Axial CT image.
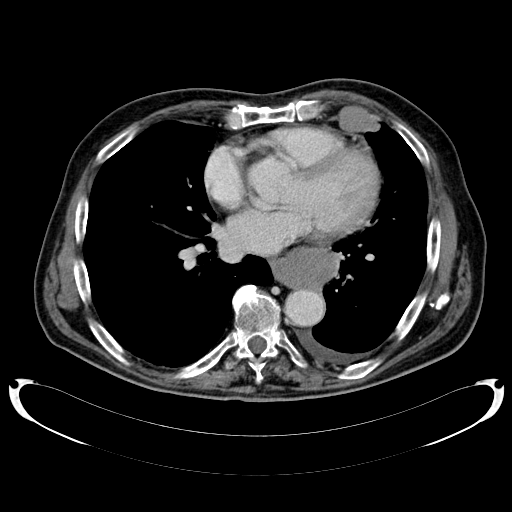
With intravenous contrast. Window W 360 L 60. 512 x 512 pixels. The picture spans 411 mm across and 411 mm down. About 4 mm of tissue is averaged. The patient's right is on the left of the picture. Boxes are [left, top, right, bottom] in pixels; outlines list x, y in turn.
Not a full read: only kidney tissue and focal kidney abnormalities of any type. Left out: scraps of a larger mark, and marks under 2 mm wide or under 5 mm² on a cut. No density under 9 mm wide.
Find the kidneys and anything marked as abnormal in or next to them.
No kidney is on this slice, which lies about 11 cm above the level of the kidneys.